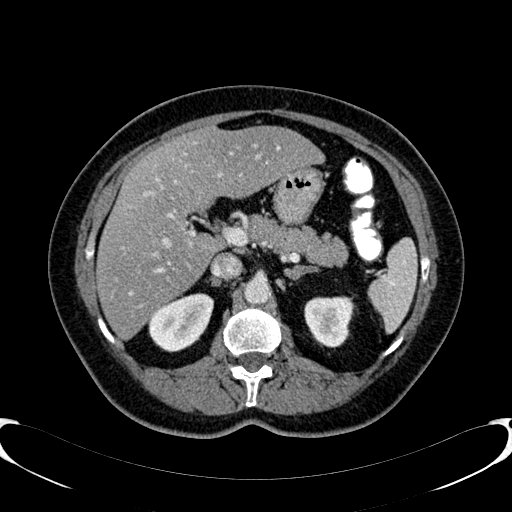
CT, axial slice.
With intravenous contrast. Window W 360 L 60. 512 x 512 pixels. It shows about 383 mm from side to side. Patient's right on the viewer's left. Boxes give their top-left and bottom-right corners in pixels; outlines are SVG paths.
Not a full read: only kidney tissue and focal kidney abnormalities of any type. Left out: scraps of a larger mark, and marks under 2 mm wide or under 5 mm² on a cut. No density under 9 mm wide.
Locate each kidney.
Right kidney tissue: x1=147 y1=292 x2=216 y2=354; the slice crosses its upper pole. The left renal parenchyma is at x1=302 y1=295 x2=356 y2=349, cut through its upper pole.
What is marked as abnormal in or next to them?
No abnormality is recorded in either kidney on this cut.